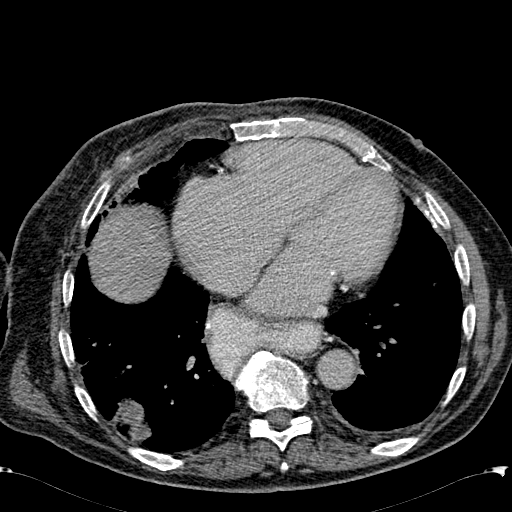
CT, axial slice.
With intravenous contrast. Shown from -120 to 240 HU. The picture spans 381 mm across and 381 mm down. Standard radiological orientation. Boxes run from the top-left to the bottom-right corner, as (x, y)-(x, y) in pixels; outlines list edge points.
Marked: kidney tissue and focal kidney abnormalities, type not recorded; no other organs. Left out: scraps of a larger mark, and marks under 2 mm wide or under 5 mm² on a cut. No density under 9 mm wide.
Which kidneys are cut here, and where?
No kidney is on this slice, which lies roughly 8 cm above the level of the kidneys.
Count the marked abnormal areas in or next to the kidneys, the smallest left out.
None.